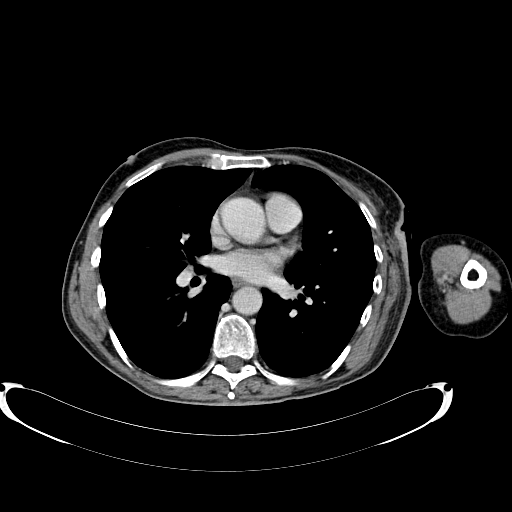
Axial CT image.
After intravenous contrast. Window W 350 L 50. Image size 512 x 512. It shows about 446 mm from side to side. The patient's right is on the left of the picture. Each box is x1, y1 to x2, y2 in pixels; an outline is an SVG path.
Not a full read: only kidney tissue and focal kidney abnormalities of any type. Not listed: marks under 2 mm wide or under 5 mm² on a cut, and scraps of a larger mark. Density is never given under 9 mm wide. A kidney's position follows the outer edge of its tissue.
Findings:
The slice lies above the level of the kidneys, by about 13 cm; no kidney tissue is cut.